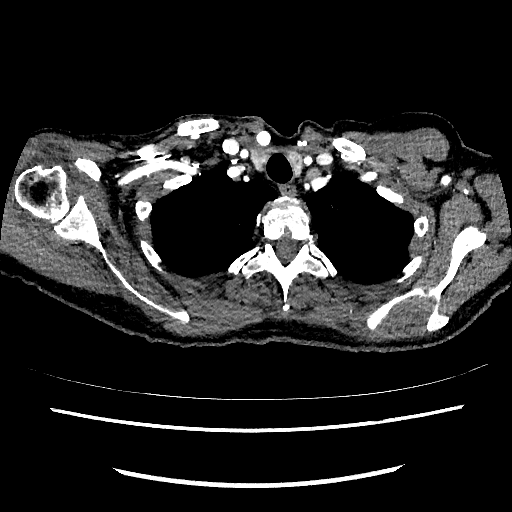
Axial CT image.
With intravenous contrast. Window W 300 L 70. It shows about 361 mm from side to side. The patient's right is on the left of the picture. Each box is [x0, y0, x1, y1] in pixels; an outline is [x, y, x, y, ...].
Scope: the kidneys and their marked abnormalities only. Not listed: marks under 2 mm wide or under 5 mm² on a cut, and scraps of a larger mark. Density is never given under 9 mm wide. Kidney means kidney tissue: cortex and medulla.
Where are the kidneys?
The slice lies above the level of the kidneys, by roughly 21 cm; no kidney tissue is cut.
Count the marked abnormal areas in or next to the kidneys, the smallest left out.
None.